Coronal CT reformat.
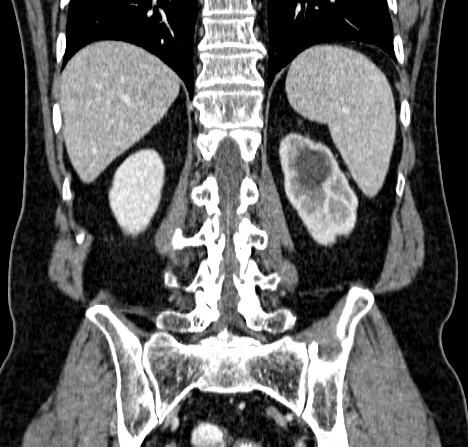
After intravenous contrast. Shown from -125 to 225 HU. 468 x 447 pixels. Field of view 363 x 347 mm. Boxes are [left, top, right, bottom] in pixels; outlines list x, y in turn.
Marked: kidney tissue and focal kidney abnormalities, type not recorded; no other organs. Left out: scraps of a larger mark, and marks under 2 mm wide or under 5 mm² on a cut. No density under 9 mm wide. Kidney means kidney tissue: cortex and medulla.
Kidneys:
Right kidney tissue: outline [144, 149, 154, 149, 159, 155, 164, 166, 164, 176, 161, 185, 160, 199, 156, 211, 144, 228, 140, 230, 137, 234, 126, 234, 118, 226, 116, 216, 112, 207, 111, 193, 113, 184, 115, 182, 115, 172, 120, 164, 129, 159, 135, 153, 138, 153]. Left kidney tissue: outline [289, 133, 298, 133, 304, 135, 313, 141, 317, 141, 325, 145, 333, 153, 336, 163, 343, 172, 345, 177, 347, 178, 349, 186, 357, 199, 356, 220, 351, 232, 347, 236, 342, 236, 334, 242, 323, 244, 312, 236, 306, 228, 303, 220, 293, 207, 286, 192, 285, 177, 283, 174, 280, 157, 281, 141].
No focal abnormality is marked in either kidney on this image.